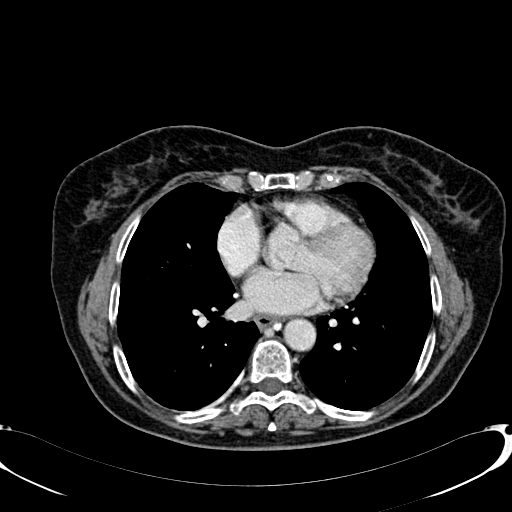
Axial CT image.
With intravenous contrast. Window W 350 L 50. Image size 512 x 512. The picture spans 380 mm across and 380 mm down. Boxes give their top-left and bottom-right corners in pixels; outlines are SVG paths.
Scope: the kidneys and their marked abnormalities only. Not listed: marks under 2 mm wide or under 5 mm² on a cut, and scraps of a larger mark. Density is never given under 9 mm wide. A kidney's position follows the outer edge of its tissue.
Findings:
The slice lies above the level of the kidneys, by roughly 10 cm; no kidney tissue is cut.